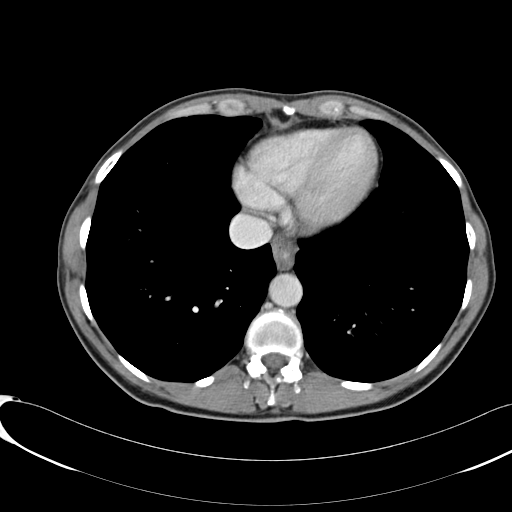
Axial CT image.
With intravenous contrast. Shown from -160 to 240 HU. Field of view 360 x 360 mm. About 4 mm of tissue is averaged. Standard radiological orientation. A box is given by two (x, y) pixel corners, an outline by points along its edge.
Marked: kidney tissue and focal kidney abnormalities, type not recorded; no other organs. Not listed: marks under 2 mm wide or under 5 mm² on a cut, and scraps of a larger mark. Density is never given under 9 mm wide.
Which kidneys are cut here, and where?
This slice is about 3 cm above the level of the kidneys and shows no kidney.
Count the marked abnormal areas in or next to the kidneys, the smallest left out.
None.